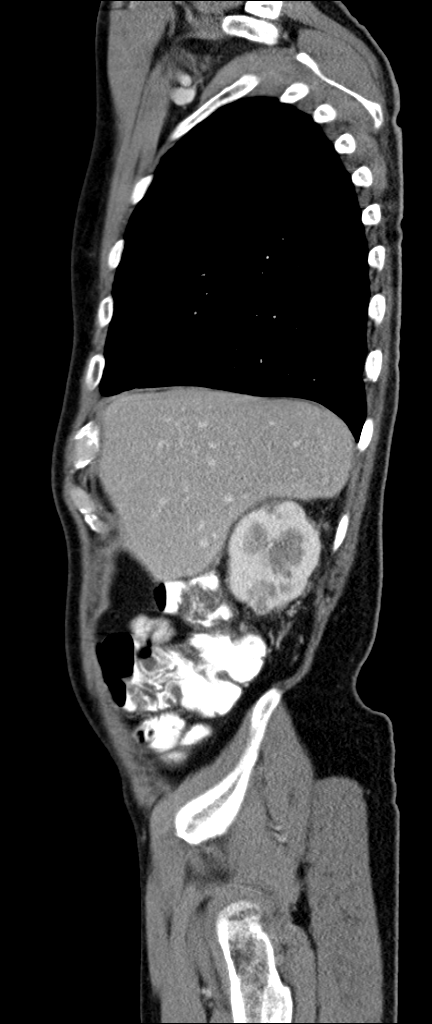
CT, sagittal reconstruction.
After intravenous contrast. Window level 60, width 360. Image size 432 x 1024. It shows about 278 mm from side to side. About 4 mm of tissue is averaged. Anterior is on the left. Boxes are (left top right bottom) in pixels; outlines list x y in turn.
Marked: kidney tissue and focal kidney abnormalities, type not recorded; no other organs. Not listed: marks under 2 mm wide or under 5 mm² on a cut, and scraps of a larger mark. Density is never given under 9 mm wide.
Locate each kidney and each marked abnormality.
Right kidney tissue: outline (281 500 293 501 298 504 304 511 306 519 309 524 317 532 320 547 318 562 314 570 305 580 300 593 295 598 279 607 269 610 267 609 265 604 267 598 256 598 256 596 255 595 254 597 250 598 255 599 254 609 242 601 233 592 229 583 230 564 232 561 229 541 236 528 248 513 255 509 268 506 276 501).
| Finding and side | Description | Size on this cut | Attenuation | Position |
|---|---|---|---|---|
| focal lesion, right kidney | - | 22 x 16 mm | about 85 HU inside, lower than the kidney tissue beside it (about 145 HU) | outline (265 582 270 582 275 586 275 596 270 597 270 595 267 592 256 592 255 593 258 596 267 597 266 606 270 610 269 613 266 614 256 614 254 610 255 609 254 600 249 598 254 593 252 590 255 589 258 586 257 586 258 584) |
| focal lesion, right kidney | - | 7 x 4 mm | - | (279 583 292 592) |